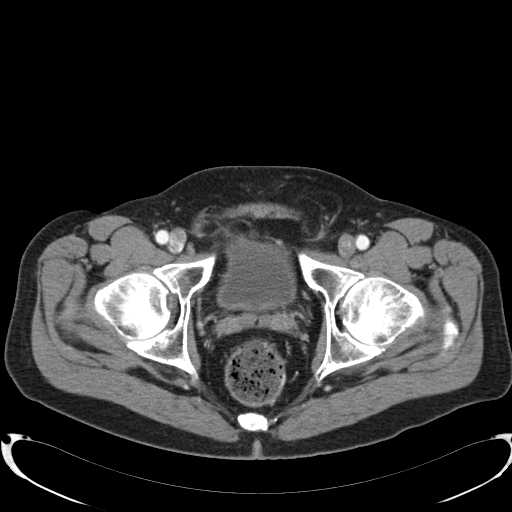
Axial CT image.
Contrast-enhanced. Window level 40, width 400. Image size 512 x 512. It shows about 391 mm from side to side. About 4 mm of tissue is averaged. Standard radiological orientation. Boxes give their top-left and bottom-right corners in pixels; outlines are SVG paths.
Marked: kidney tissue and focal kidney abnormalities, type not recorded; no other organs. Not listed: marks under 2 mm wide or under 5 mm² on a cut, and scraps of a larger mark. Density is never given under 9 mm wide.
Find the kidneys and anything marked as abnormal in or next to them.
This slice is roughly 16 cm below the level of the kidney and shows no kidney.